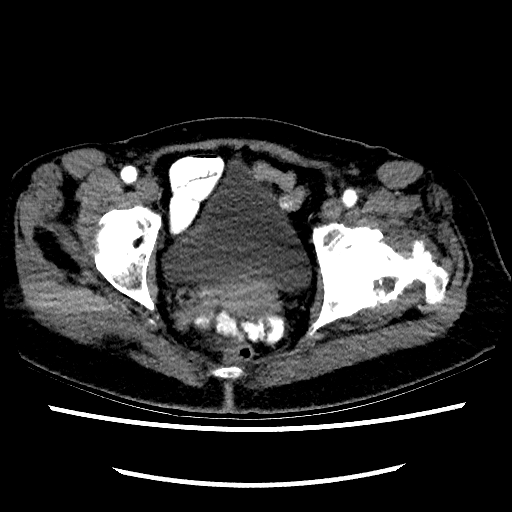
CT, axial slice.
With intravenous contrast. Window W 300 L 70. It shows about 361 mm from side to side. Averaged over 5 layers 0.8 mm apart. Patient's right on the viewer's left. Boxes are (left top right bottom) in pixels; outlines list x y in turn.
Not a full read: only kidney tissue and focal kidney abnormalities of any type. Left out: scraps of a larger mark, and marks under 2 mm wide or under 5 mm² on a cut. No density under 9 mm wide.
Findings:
The slice lies below the level of the kidneys, by about 13 cm; no kidney tissue is cut.